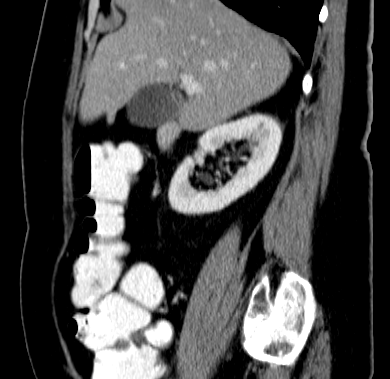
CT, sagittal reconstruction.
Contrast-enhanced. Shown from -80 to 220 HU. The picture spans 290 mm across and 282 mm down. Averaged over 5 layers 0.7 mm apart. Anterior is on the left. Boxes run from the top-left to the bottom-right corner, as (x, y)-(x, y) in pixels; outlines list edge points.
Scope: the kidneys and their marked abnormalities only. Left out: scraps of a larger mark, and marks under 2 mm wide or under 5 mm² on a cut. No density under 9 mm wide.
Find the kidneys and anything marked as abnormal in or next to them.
Right kidney tissue: outline (251, 113) (266, 114) (276, 121) (282, 131) (282, 141) (280, 143) (279, 149) (277, 151) (277, 156) (271, 169) (253, 189) (219, 211) (201, 212) (195, 214) (185, 214) (176, 211) (169, 201) (168, 193) (172, 178) (180, 164) (186, 158) (191, 157) (193, 159) (193, 166) (189, 174) (189, 180) (196, 191) (206, 191) (210, 189) (216, 189) (218, 186) (225, 185) (246, 163) (251, 156) (251, 150) (249, 144) (244, 139) (229, 142) (213, 153) (208, 152) (204, 154) (200, 146) (200, 138) (207, 129) (210, 129) (216, 125) (221, 125) (229, 121) (236, 121) (242, 117) (246, 117).